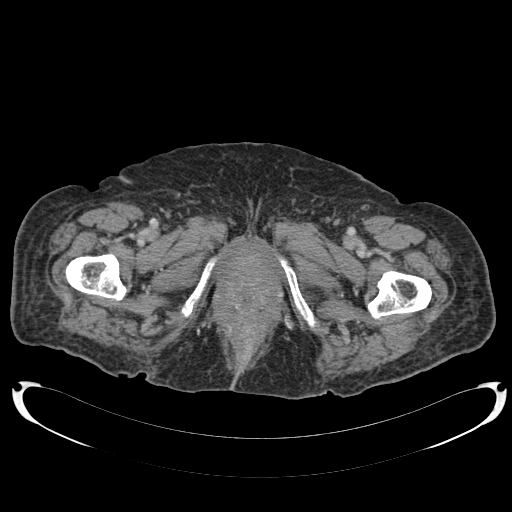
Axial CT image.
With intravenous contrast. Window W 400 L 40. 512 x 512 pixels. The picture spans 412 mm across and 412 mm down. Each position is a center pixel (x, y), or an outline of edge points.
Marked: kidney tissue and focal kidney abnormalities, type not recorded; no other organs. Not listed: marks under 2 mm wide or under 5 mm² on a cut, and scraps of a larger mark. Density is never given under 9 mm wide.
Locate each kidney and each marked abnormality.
This slice is about 21 cm below the level of the kidneys and shows no kidney.